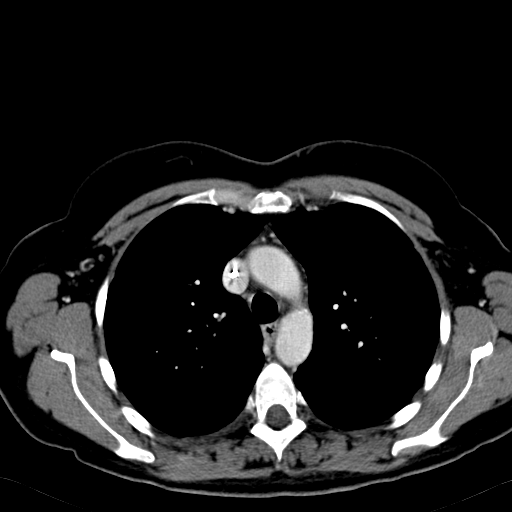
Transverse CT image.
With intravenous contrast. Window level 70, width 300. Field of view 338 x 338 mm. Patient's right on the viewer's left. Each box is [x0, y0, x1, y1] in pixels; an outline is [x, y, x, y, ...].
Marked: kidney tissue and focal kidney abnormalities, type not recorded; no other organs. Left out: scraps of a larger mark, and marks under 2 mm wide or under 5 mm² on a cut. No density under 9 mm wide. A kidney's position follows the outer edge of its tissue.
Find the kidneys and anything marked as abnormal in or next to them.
This slice is about 16 cm above the level of the kidneys and shows no kidney.